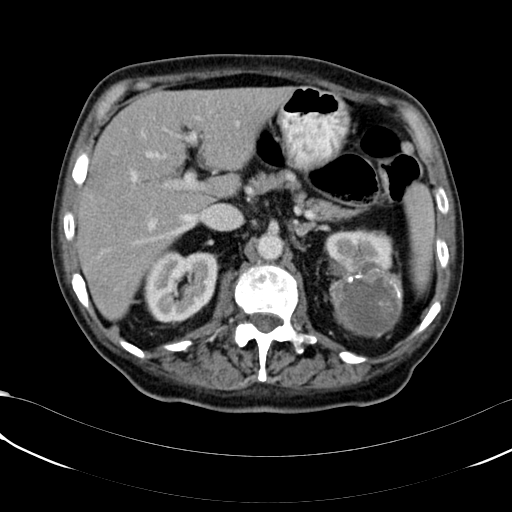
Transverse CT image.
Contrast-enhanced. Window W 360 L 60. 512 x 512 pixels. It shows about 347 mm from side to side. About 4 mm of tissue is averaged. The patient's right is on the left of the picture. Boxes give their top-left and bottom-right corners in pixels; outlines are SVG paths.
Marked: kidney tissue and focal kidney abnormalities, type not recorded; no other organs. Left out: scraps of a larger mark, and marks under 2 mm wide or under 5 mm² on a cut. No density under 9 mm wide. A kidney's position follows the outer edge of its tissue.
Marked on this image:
Right kidney x1=144 y1=252 x2=220 y2=324; the slice crosses its upper third. Left kidney tissue: outline M359 231L376 232L385 237L389 241L391 255L386 271L373 265H368L359 272L343 274L333 267L332 262H330V257L327 248V239L331 235L343 233L340 232Z.
The left kidney has a focal lesion of 5.2 x 4.8 cm, outline M367 265H374L381 268L384 271V270L397 276L401 282L402 308L400 318L394 328L390 331H387L382 336H365L352 332L339 325L335 319L336 312L330 292V284L340 279L342 275L358 272Z; about 50 HU inside, darker than the nearby kidney tissue (about 95 HU).
The right kidney shows no marked focal lesion here.